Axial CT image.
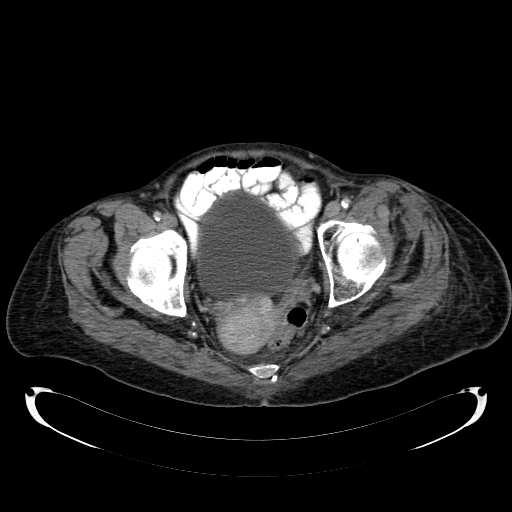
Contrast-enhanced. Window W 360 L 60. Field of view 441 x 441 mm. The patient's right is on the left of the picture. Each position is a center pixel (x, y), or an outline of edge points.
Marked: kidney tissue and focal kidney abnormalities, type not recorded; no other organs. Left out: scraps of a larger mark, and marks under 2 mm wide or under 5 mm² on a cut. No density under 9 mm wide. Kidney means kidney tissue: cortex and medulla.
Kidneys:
The slice lies below the level of the kidneys, by about 10 cm; no kidney tissue is cut.